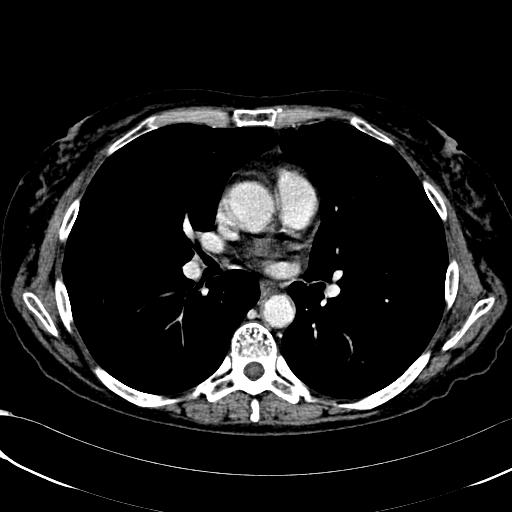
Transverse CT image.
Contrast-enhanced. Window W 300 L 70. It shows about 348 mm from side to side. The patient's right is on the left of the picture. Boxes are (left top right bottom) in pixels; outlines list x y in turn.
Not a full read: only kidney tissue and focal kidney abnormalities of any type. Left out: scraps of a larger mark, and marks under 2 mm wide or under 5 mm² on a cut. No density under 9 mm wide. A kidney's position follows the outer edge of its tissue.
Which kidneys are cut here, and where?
No kidney is on this slice, which lies about 14 cm above the level of the kidneys.
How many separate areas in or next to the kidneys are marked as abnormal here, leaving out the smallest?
None.